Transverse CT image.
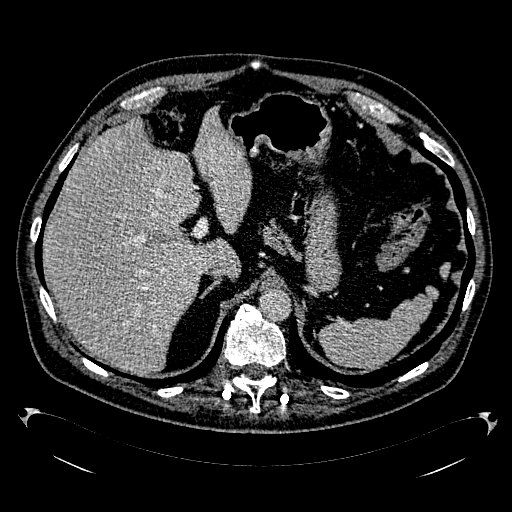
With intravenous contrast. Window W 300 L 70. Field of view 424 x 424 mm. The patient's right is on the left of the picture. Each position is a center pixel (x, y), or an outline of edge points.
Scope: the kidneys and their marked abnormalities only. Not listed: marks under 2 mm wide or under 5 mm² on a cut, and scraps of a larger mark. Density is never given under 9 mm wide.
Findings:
The slice lies above the level of the kidney, by less than 3 cm; no kidney tissue is cut.